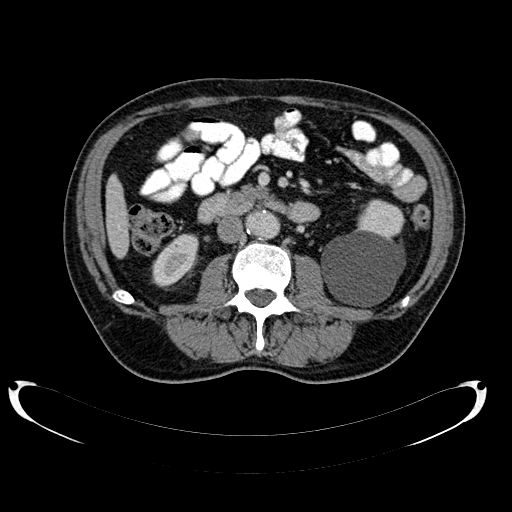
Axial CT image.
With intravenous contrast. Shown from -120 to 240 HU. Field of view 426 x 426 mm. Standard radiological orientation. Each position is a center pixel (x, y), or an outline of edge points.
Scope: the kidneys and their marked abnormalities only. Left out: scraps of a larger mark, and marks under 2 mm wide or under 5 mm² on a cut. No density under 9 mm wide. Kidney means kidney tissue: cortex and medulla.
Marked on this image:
Right kidney tissue: outline (191, 235) (195, 236) (197, 240) (197, 255) (189, 271) (178, 281) (174, 282) (169, 286) (162, 287) (156, 284) (153, 277) (153, 268) (163, 250) (175, 239) (181, 236), cut through its lower third. Left kidney tissue: outline (371, 201) (381, 201) (389, 203) (397, 207) (404, 215) (404, 224) (402, 230) (392, 237) (392, 240) (374, 232) (364, 230) (352, 232) (356, 227) (366, 205).
[{"finding": "lesion", "kidney": "right", "notes": "smaller than 5 mm in this plane", "location": "center (176, 246)"},
{"finding": "lesion", "kidney": "left", "size": "72 x 67 mm", "density": "attenuation near 5 HU, close to water in density, darker than the nearby kidney tissue (about 125 HU)", "location": "outline (358, 230) (379, 233) (396, 243) (402, 243) (407, 255) (406, 265) (396, 283) (392, 294) (384, 302) (372, 307) (353, 307) (343, 304) (336, 300) (327, 288) (321, 269) (321, 255) (328, 243) (337, 236) (345, 236)"}]